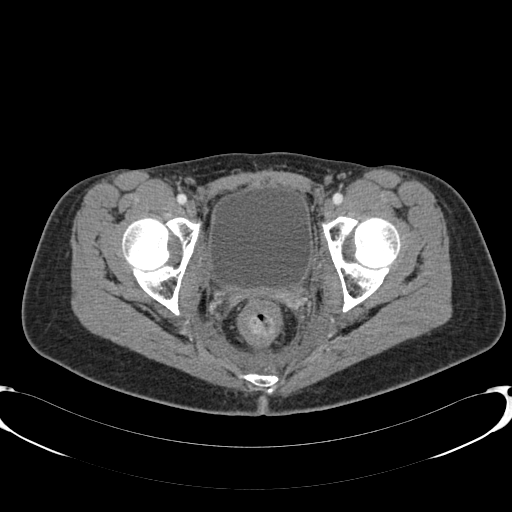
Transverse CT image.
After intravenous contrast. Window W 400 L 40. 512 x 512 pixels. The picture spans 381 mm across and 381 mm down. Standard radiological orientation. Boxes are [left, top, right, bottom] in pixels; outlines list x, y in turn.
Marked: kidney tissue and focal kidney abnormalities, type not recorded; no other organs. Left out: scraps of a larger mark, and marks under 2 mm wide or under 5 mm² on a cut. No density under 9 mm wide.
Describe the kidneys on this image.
This slice is roughly 14 cm below the level of the kidneys and shows no kidney.